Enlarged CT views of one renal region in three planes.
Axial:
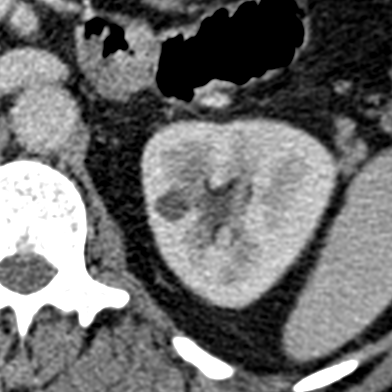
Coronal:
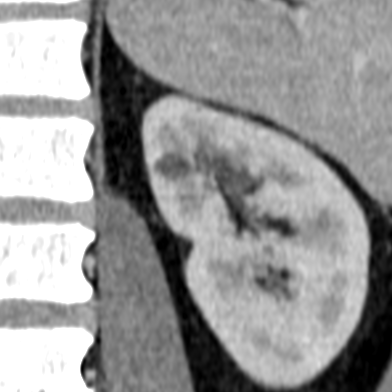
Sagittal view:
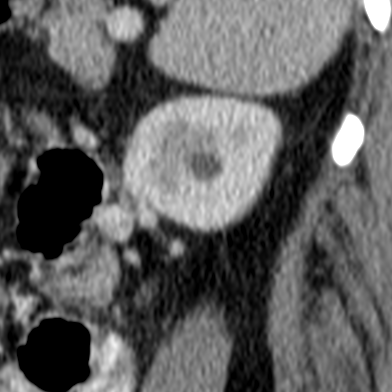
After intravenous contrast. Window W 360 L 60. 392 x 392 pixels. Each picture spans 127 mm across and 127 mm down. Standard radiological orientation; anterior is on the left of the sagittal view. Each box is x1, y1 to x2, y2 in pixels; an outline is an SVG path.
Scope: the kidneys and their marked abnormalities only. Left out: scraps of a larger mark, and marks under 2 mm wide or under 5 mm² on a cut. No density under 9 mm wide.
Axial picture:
Left kidney tissue: x1=137 y1=118 x2=338 y2=309; the slice crosses its upper third.
| Finding and side | Description | Size on this cut | Attenuation | Position |
|---|---|---|---|---|
| lesion, left kidney | medial part | 12 x 10 mm | about 10 HU inside, close to water in density | x1=152 y1=187 x2=192 y2=222 |
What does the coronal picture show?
The left renal parenchyma is at x1=139 y1=94 x2=375 y2=391.
| Finding and side | Description | Size on this cut | Attenuation | Position |
|---|---|---|---|---|
| lesion, left kidney | medial upper third | 12 x 10 mm | - | x1=152 y1=151 x2=193 y2=183 |
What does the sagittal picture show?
The left renal parenchyma is at x1=119 y1=94 x2=285 y2=236.
| Finding and side | Description | Size on this cut | Attenuation | Position |
|---|---|---|---|---|
| lesion, left kidney | - | 12 x 10 mm | - | x1=185 y1=149 x2=225 y2=183 |
Axial x1=152 y1=187 x2=192 y2=222, coronal x1=152 y1=151 x2=193 y2=183 and sagittal x1=185 y1=149 x2=225 y2=183 show the same lesion: left kidney, medial upper third, 12 mm wide, 12 mm deep and 10 mm tall on these cuts.